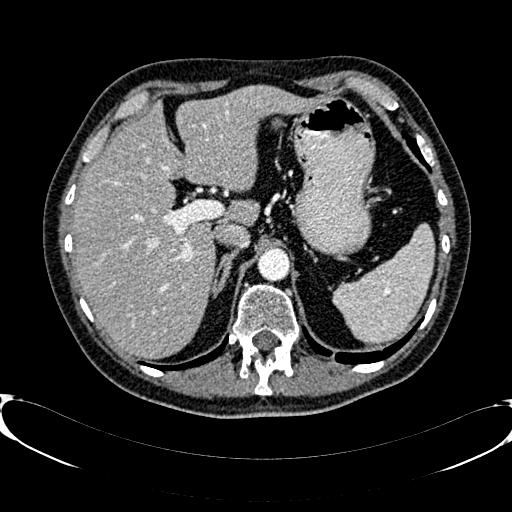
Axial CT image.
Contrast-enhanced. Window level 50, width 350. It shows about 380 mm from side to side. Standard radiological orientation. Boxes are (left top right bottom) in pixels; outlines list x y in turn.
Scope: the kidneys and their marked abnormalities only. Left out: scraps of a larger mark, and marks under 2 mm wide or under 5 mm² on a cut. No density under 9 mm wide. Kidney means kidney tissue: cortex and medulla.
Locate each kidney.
The slice lies above the level of the kidneys, by less than 3 cm; no kidney tissue is cut.
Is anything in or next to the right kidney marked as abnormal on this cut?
No.
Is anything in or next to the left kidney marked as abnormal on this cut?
No.